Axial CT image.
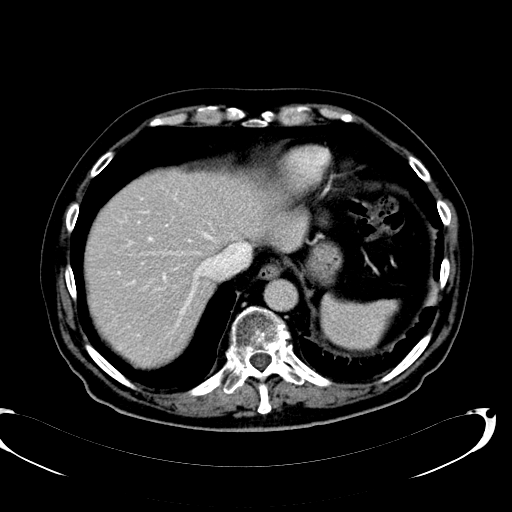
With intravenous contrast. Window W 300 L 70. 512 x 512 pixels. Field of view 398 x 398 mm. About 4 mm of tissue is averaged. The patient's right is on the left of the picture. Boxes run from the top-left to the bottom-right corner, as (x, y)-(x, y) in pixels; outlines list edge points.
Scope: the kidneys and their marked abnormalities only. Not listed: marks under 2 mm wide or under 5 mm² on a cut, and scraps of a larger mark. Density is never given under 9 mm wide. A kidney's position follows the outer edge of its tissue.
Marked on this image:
The slice lies above the level of the kidneys, by roughly 6 cm; no kidney tissue is cut.